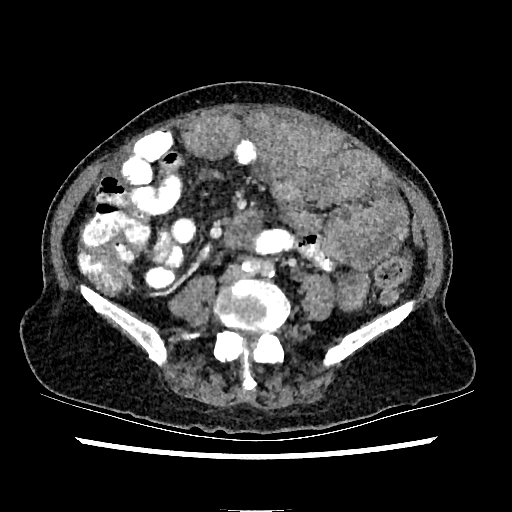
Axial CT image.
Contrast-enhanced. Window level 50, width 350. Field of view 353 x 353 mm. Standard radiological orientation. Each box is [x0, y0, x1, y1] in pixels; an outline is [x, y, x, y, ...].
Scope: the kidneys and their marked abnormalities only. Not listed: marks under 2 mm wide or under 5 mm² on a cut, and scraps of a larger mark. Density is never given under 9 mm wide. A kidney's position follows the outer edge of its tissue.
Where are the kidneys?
No kidney is on this slice, which lies less than 3 cm below the level of the kidneys.
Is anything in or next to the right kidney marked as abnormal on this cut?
No.
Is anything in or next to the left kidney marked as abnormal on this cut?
No.